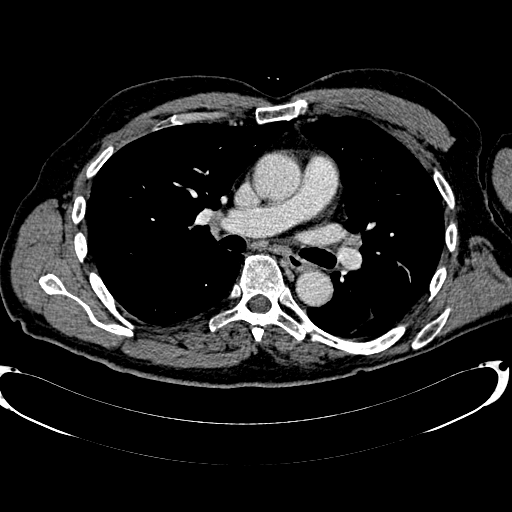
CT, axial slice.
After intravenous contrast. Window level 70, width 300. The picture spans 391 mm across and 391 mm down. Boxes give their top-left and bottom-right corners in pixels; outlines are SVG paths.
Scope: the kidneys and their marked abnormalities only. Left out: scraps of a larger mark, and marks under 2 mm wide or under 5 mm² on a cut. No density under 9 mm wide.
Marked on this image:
No kidney is on this slice, which lies about 16 cm above the level of the kidneys.